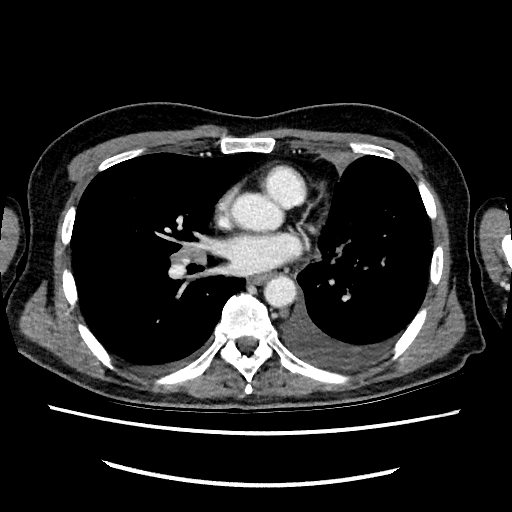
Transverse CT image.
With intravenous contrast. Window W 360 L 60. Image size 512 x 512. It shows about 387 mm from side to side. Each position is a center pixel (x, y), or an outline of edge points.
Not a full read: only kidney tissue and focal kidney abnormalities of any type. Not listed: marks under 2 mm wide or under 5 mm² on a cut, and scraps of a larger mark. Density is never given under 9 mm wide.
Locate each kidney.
The slice lies above the level of the kidney, by roughly 13 cm; no kidney tissue is cut.
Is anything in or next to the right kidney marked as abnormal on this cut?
No.
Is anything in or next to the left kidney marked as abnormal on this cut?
No.